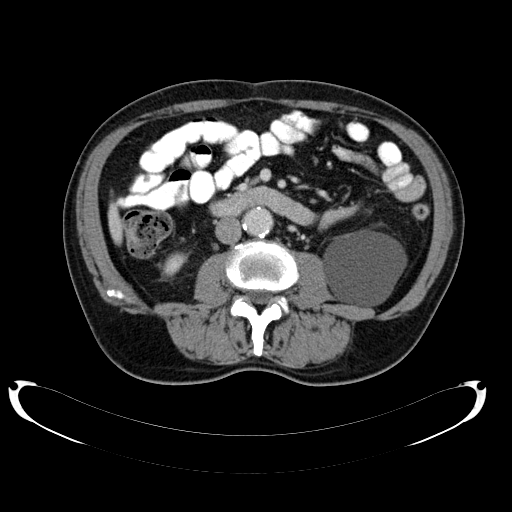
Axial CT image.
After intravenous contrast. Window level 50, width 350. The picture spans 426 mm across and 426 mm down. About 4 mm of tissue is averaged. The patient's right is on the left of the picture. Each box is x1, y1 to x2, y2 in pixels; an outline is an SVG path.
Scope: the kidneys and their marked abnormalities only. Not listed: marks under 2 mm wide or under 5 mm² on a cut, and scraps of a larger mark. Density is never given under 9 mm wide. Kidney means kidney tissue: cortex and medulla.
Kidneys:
Right kidney tissue: outline M172 255H179L182 258V263L178 271H176L174 273H167L165 270V266L168 258Z, cut through its lower pole. No left kidney tissue is outlined on this cut, only the focal lesion.
The left kidney has a focal lesion of 71 x 64 mm, outline M358 230H372L388 235L398 240L408 257L406 267L396 283L392 294L380 304L371 307L350 305L339 300L331 291L326 282L322 265L325 250L333 241L334 237Z; mean about 5 HU, near water density.
The right kidney shows no marked focal lesion here.